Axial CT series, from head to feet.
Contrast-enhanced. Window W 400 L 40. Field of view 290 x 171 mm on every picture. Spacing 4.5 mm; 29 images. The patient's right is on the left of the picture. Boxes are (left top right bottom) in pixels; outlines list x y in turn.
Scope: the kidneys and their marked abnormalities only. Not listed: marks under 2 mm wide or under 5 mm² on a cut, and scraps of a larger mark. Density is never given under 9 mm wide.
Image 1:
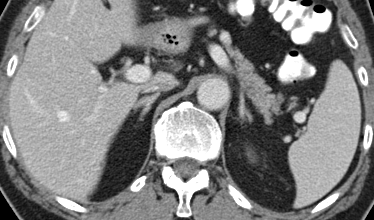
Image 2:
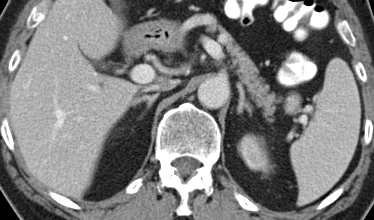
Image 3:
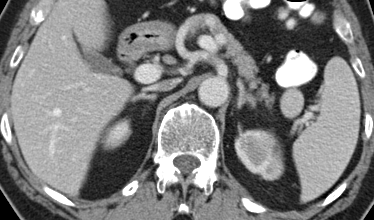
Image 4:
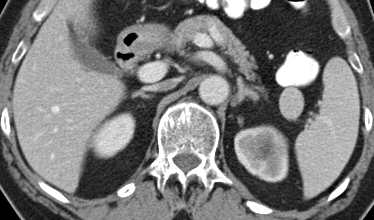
The left kidney comes into view on image 2. The right kidney comes into view on image 3. No focal abnormality is marked on images 1 to 4.
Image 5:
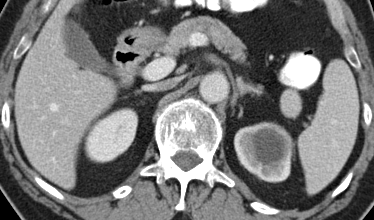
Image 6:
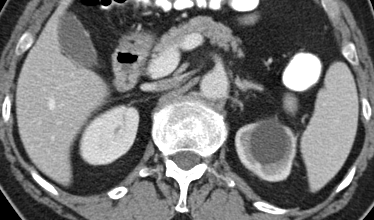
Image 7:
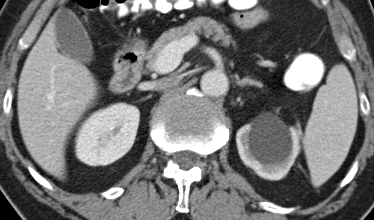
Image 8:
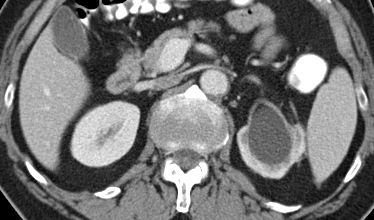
Image 7: right kidney (74 102 142 168) and left kidney (234 123 302 182). No focal abnormality is marked on images 5 to 8.
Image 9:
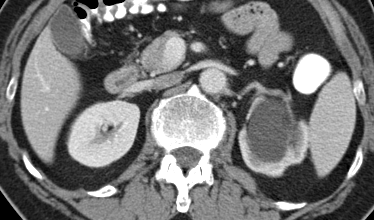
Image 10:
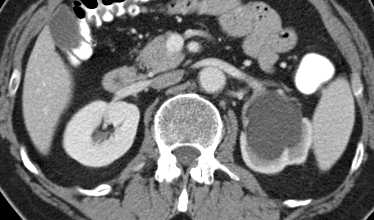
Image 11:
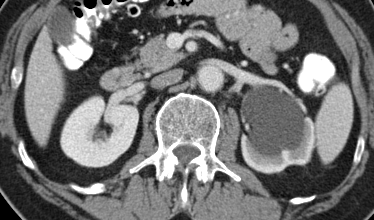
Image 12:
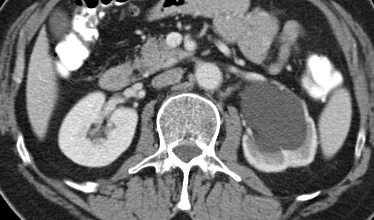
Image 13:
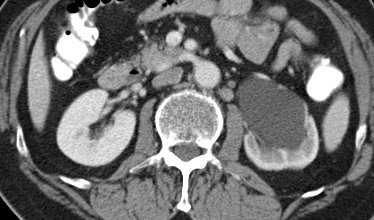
Image 9: right kidney (67 99 142 170) and left kidney (236 121 310 178). Images 9 to 13: no focal abnormality recorded.
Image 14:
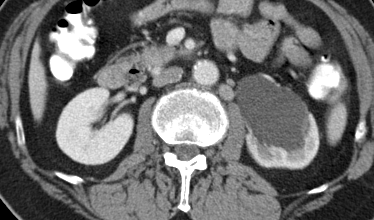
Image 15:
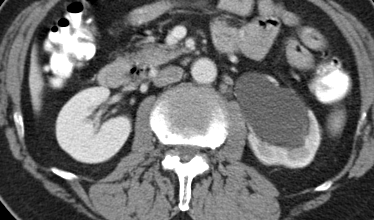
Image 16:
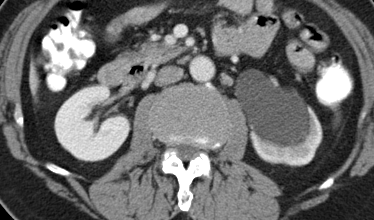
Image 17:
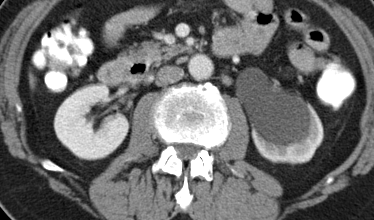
Image 15: right kidney (54 85 133 166) and left kidney (246 108 323 171). Images 14 to 17: no focal abnormality recorded.
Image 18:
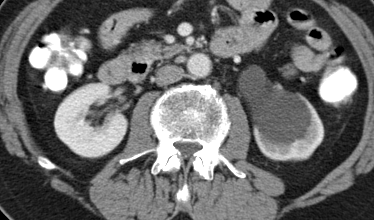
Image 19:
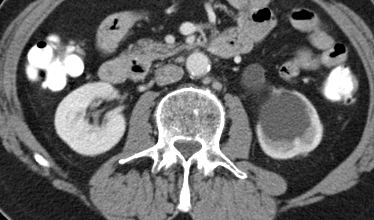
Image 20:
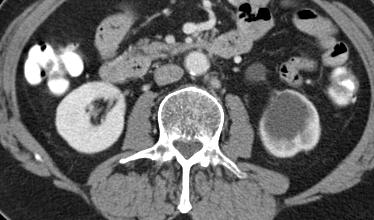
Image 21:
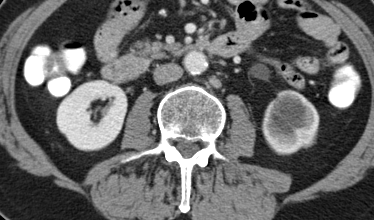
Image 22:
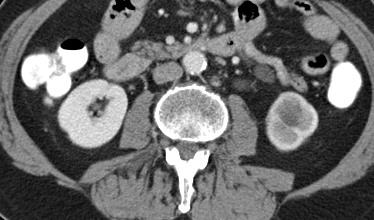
Image 20: right kidney (54 80 126 155) and left kidney (258 88 323 159). No focal abnormality is marked on images 18 to 22.
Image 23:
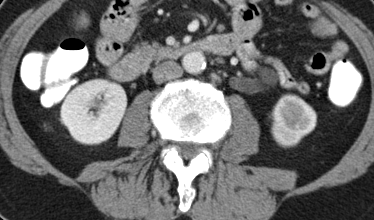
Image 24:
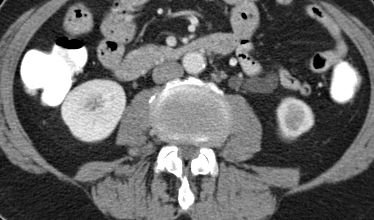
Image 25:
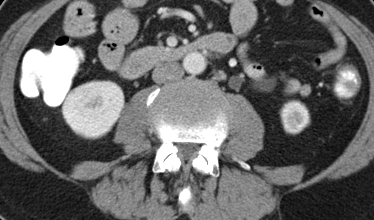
On image 24, right kidney (59 77 128 143) and left kidney (276 95 316 142). No focal abnormality is marked on images 23 to 25.
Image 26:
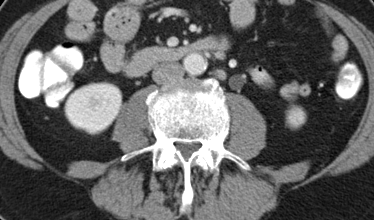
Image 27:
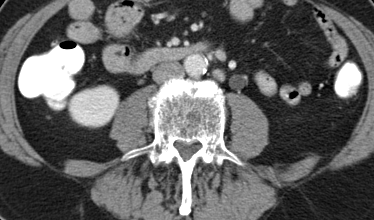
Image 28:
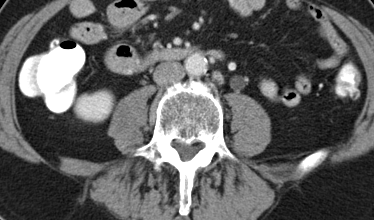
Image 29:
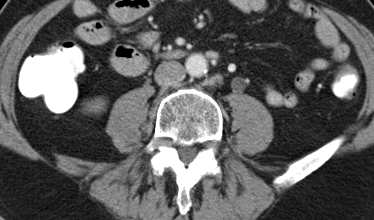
On image 26, right kidney (63 81 123 133) and left kidney (285 104 308 130). Images 26 to 29: no focal abnormality recorded. Left kidney: last seen on image 26. The right kidney ends on image 29.
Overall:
The right kidney measures about 12.5 cm from pole to pole (tissue volume about 190 mL), with no marked focal abnormalities.
The left kidney measures about 12.5 cm from pole to pole (tissue volume about 110 mL), with no marked focal abnormalities.